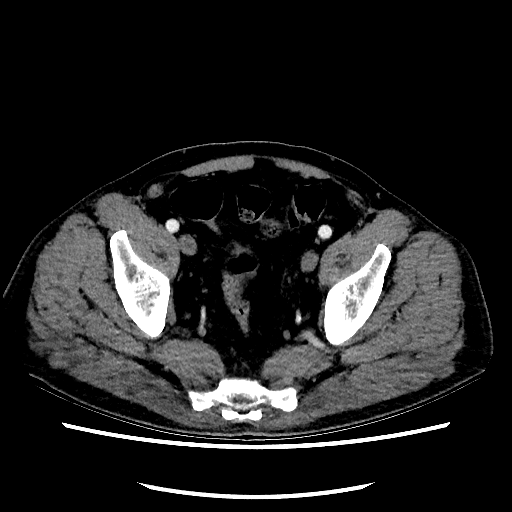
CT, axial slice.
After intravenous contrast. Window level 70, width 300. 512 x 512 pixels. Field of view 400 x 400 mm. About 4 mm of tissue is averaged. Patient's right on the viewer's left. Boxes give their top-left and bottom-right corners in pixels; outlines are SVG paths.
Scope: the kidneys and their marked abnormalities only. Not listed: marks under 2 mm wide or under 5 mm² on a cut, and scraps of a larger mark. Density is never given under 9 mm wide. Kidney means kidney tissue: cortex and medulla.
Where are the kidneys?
This slice is roughly 14 cm below the level of the kidneys and shows no kidney.
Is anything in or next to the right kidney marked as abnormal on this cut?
No.
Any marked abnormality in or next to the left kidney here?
No.